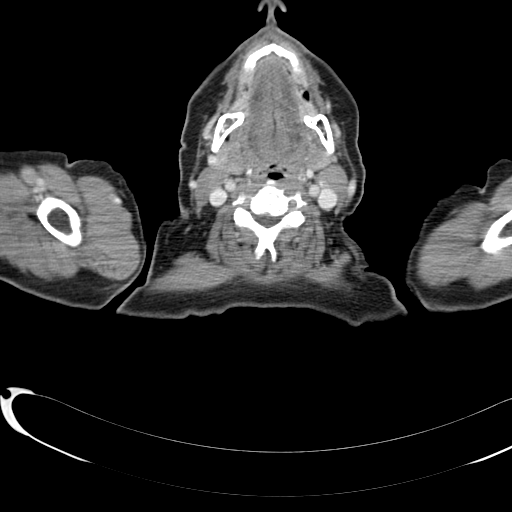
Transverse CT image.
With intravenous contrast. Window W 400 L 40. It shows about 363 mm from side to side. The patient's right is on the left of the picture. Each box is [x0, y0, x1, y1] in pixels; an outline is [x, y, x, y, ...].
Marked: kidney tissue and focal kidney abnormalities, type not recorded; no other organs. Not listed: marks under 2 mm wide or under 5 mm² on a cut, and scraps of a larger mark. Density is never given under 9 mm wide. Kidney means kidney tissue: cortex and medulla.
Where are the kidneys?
This slice is about 30 cm above the level of the kidneys and shows no kidney.
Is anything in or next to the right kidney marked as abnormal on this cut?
No.
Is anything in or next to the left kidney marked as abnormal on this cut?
No.